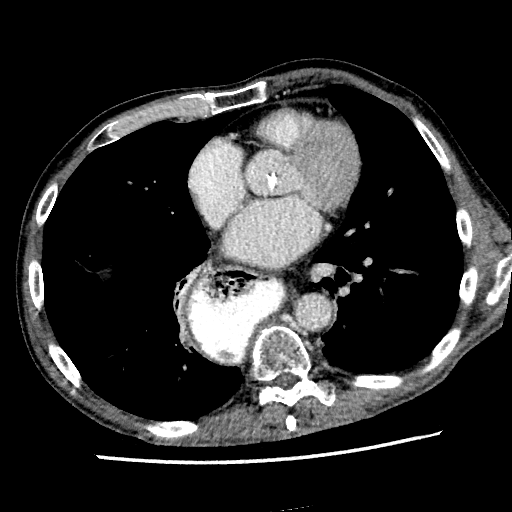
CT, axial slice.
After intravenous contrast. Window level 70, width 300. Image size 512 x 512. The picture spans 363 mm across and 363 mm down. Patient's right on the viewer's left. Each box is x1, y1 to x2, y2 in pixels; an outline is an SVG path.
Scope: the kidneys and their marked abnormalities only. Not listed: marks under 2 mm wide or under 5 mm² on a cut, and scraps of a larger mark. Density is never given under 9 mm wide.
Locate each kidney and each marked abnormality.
The slice lies above the level of the kidneys, by about 6 cm; no kidney tissue is cut.